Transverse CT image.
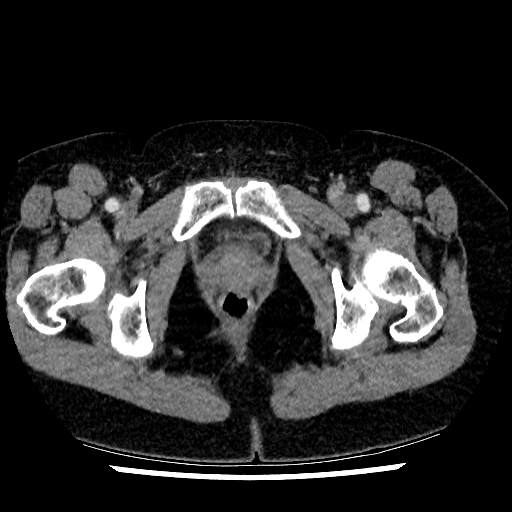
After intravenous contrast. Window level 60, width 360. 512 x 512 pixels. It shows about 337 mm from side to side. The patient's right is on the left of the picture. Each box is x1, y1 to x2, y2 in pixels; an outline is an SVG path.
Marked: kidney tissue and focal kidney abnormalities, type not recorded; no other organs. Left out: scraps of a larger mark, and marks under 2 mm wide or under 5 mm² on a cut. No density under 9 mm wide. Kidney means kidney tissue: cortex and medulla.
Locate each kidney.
No kidney is on this slice, which lies about 19 cm below the level of the kidneys.
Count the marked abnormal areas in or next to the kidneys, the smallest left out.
None.